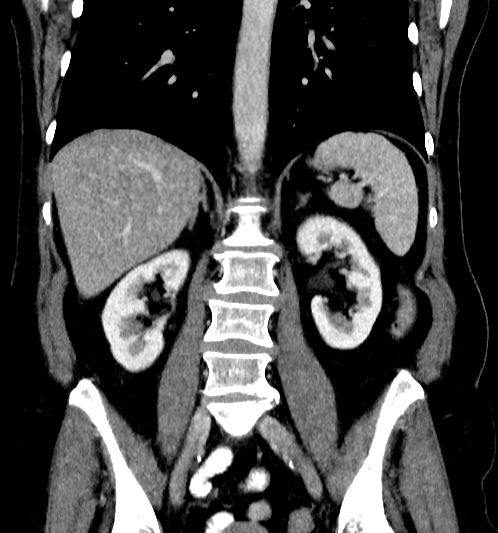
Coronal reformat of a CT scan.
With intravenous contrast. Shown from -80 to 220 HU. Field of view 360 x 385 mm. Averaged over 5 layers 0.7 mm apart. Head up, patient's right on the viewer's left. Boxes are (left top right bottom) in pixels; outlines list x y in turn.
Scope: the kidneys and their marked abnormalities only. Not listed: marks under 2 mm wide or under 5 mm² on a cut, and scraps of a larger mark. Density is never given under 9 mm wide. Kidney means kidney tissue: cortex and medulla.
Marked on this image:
The right renal parenchyma is at (100 249 191 373). Left kidney tissue: (295 215 384 351).
No focal lesion is recorded in either kidney on this cut.